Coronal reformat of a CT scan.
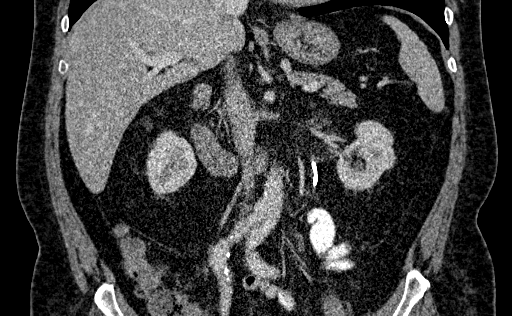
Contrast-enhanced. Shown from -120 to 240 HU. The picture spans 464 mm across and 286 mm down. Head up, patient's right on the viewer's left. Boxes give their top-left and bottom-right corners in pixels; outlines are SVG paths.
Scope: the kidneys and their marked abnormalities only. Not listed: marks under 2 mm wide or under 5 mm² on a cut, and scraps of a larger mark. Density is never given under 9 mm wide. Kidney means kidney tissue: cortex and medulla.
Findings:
Right kidney x1=144 y1=129 x2=199 y2=195. Left kidney tissue: x1=335 y1=118 x2=398 y2=192.
No focal abnormality is marked in either kidney on this image.